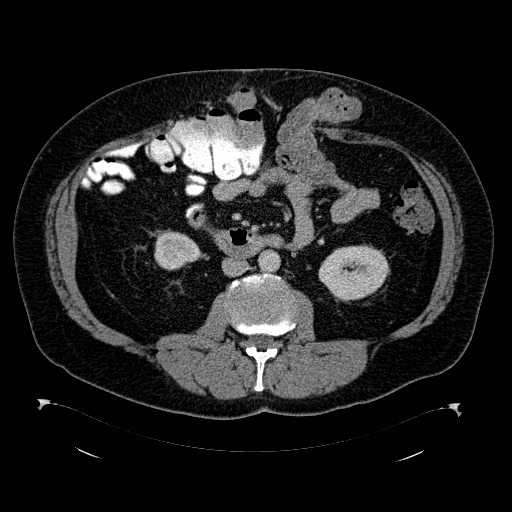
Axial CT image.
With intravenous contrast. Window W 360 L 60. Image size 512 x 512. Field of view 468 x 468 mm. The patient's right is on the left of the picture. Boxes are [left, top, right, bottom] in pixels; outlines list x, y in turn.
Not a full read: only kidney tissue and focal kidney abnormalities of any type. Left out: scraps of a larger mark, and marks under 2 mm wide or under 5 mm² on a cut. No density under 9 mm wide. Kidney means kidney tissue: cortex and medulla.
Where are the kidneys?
Right kidney tissue: [152, 229, 203, 272]; the slice crosses its lower third. The left renal parenchyma is at [317, 244, 391, 303]; the slice crosses its lower third.
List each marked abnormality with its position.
No abnormality is recorded in either kidney on this cut.